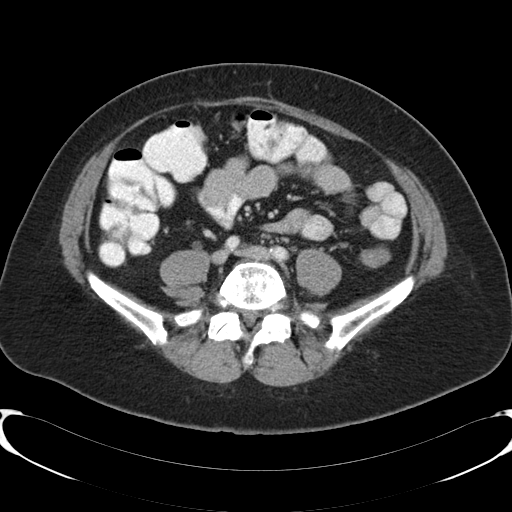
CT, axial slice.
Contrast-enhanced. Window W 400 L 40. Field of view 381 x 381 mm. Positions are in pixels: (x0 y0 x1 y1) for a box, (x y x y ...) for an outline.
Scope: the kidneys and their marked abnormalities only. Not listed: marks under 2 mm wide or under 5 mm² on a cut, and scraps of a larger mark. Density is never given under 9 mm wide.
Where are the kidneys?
The slice lies below the level of the kidneys, by roughly 3 cm; no kidney tissue is cut.
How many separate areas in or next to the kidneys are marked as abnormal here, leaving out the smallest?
None.